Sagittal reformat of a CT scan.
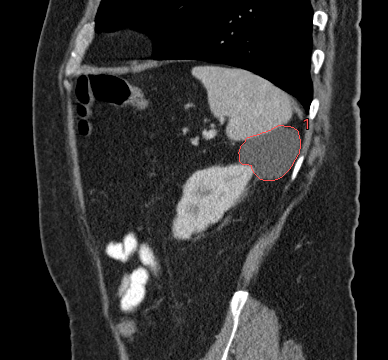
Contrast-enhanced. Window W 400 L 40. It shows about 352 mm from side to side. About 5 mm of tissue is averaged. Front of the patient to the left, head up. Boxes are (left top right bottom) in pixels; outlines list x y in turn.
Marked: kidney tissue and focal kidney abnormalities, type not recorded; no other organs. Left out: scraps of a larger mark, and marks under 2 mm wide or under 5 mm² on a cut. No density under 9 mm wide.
Left kidney (170 162 256 241).
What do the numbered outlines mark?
1. 57 x 44 mm focal lesion of the left kidney, posterior part, mean about 0 HU, close to water in density, hypodense to the adjacent parenchyma (100 HU).